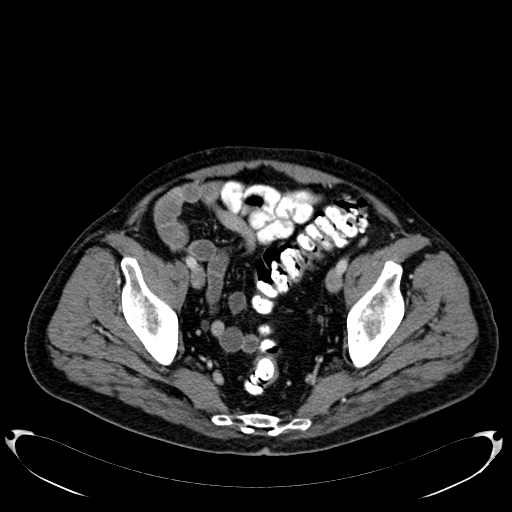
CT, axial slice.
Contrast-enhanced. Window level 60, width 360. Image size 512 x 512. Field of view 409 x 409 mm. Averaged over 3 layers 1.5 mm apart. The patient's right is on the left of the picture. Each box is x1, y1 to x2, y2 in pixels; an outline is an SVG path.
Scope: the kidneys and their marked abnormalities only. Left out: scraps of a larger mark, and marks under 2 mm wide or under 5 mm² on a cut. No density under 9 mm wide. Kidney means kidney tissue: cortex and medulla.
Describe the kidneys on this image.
The slice lies below the level of the kidneys, by about 13 cm; no kidney tissue is cut.